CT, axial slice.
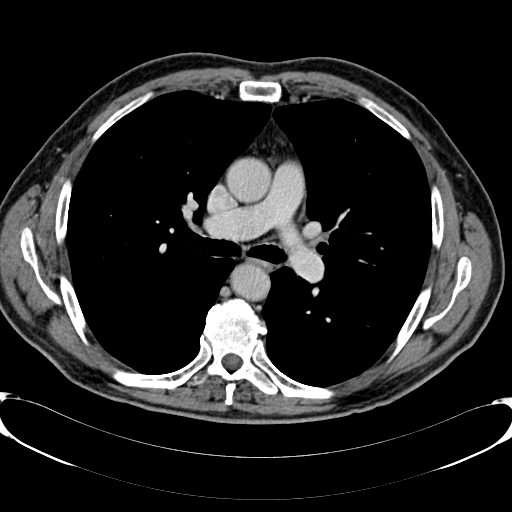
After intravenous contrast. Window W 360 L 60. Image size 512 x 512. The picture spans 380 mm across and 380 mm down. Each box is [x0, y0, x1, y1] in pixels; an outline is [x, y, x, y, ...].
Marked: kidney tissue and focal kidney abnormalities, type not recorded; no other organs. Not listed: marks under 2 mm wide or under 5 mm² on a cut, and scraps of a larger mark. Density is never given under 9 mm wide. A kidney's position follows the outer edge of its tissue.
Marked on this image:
The slice lies above the level of the kidneys, by roughly 16 cm; no kidney tissue is cut.